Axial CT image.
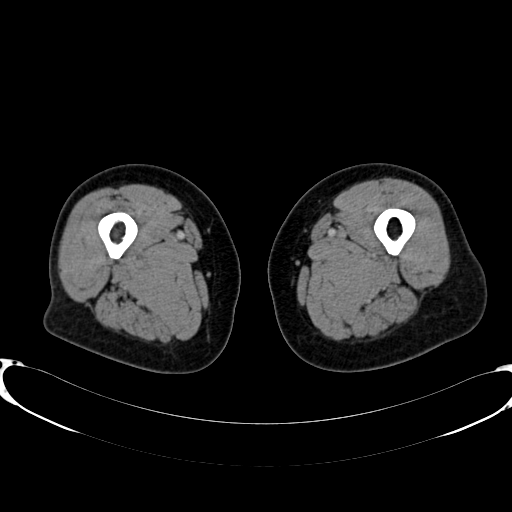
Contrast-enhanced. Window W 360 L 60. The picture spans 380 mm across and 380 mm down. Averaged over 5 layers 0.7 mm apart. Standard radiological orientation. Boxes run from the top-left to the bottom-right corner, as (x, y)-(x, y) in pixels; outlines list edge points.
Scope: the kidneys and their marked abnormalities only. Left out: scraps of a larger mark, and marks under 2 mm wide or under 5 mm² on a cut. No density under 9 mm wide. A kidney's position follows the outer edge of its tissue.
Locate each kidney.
The slice lies below the level of the kidneys, by roughly 32 cm; no kidney tissue is cut.
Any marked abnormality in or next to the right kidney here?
No.
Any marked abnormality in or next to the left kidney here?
No.